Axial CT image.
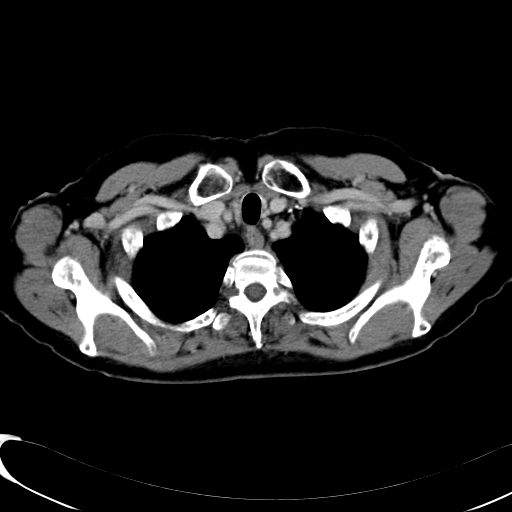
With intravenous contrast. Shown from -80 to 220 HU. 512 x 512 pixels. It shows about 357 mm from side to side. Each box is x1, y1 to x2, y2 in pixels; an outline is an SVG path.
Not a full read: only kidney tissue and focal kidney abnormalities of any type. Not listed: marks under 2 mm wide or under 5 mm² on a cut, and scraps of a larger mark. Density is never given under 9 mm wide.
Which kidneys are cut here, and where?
This slice is roughly 24 cm above the level of the kidneys and shows no kidney.
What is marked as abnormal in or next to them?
None.